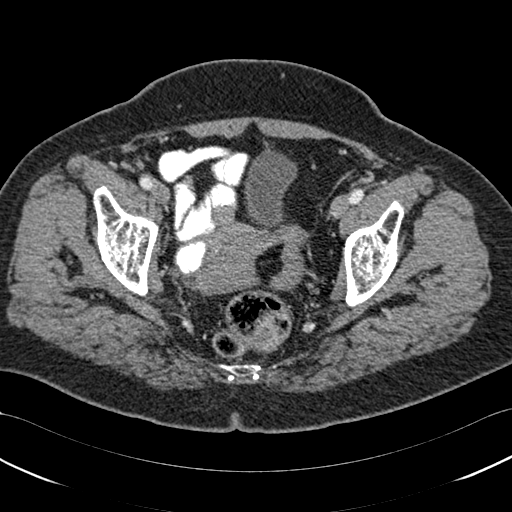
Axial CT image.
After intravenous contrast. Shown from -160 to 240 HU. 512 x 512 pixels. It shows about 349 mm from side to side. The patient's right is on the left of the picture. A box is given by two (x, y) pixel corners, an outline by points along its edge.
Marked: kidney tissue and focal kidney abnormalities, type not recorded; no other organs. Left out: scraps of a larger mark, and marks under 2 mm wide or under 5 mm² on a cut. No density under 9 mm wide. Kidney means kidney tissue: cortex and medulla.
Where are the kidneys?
No kidney is on this slice, which lies roughly 13 cm below the level of the kidneys.
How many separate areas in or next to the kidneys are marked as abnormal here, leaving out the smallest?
None.